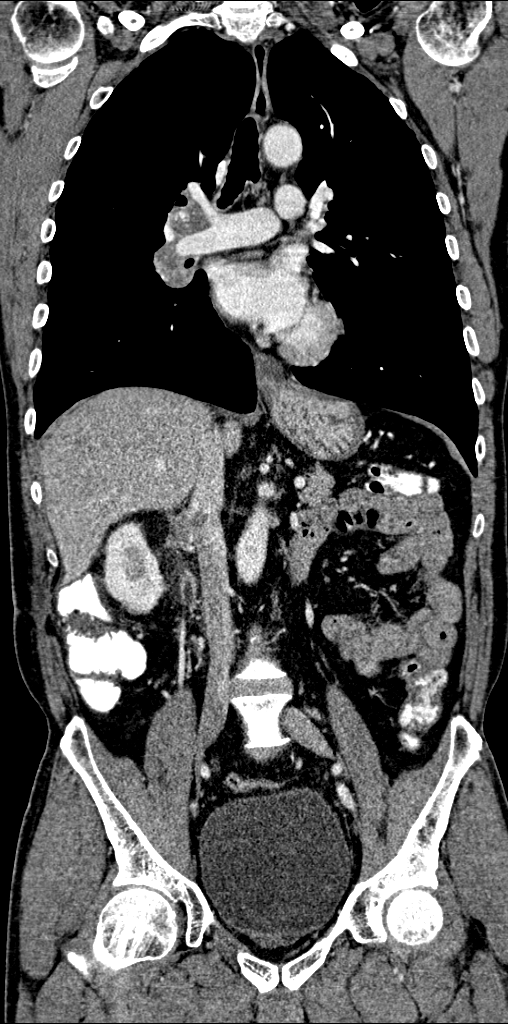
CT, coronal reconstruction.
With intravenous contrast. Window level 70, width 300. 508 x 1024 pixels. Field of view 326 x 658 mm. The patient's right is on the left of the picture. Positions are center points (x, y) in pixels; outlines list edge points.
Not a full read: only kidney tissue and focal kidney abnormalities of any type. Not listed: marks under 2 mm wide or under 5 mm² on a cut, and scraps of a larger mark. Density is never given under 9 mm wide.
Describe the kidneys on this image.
Right kidney tissue: outline (129, 524) (136, 525) (143, 535) (147, 542) (147, 548) (149, 550) (150, 555) (156, 558) (158, 568) (161, 573) (162, 593) (154, 609) (147, 613) (137, 613) (126, 608) (111, 593) (106, 580) (106, 542) (115, 530) (120, 529). The left kidney is not seen on this cut.